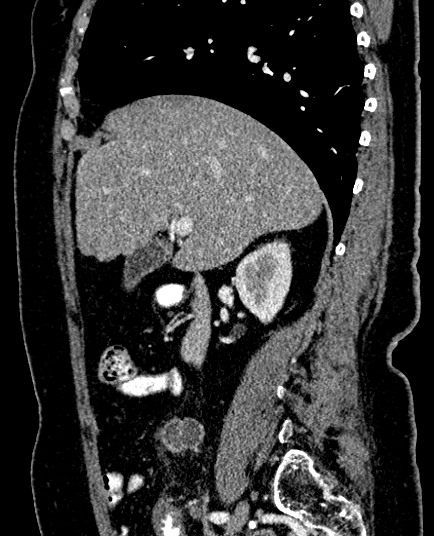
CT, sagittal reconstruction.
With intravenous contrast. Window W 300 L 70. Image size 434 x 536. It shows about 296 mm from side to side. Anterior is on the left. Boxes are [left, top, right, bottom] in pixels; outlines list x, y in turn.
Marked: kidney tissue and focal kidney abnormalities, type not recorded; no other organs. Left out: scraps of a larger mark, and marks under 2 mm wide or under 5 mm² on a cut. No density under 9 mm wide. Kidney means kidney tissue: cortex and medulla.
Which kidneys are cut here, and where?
The right renal parenchyma is at [231, 236, 294, 325].
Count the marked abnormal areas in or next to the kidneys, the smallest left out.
None.
No abnormality is recorded in the right kidney on this cut.